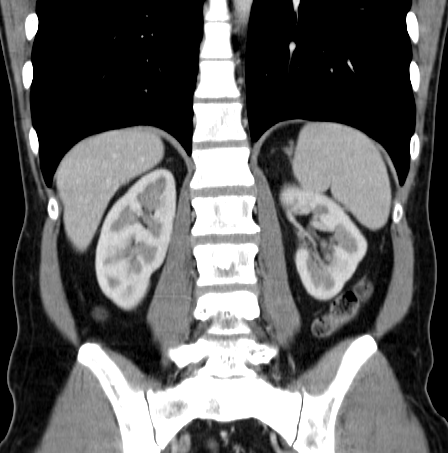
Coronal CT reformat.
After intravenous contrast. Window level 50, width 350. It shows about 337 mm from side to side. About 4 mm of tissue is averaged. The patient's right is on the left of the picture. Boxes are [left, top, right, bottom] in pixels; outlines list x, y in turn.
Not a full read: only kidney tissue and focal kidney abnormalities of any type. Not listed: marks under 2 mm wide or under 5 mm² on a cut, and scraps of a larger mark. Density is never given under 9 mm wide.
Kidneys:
Right kidney tissue: [93, 168, 178, 310]. Left kidney tissue: [279, 184, 369, 303].
No focal abnormality is marked in either kidney on this image.